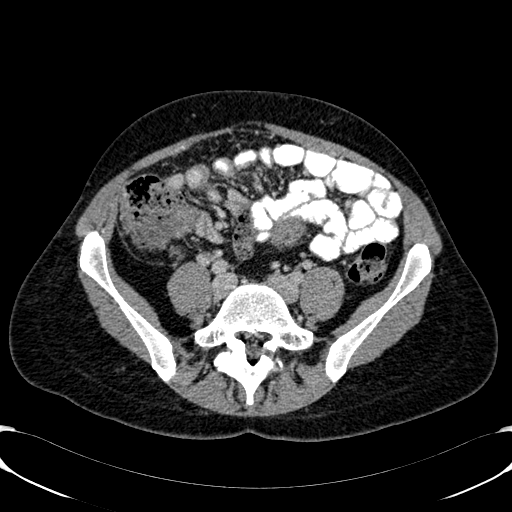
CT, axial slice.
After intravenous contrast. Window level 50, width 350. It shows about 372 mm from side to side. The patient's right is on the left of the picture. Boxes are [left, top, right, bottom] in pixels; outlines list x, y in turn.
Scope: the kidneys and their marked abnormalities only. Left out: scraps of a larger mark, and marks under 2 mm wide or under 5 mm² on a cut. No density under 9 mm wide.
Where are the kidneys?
This slice is roughly 4 cm below the level of the kidneys and shows no kidney.
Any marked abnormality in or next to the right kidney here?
No.
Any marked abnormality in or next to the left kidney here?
No.